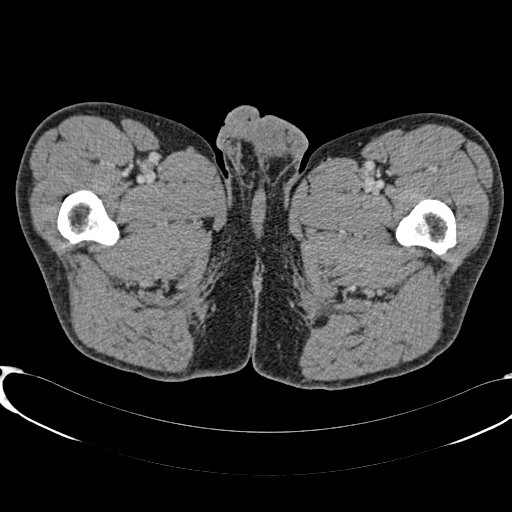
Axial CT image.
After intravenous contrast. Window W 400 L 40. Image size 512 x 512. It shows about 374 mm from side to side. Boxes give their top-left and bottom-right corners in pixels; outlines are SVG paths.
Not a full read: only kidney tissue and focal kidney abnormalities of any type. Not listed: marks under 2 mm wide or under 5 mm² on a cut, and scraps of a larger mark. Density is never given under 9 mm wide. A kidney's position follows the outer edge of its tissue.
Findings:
The slice lies below the level of the kidneys, by roughly 27 cm; no kidney tissue is cut.